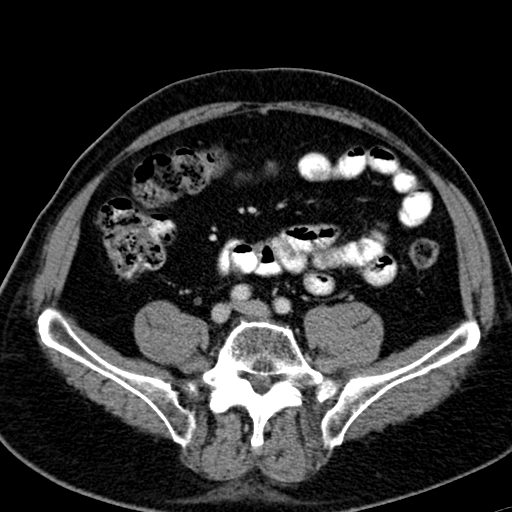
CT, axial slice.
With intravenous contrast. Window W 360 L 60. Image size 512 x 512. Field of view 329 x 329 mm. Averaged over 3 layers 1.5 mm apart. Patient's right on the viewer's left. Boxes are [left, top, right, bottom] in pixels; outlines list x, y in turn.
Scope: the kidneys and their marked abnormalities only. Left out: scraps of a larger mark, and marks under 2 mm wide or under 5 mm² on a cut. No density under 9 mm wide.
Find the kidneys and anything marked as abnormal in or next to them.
The slice lies below the level of the kidneys, by about 3 cm; no kidney tissue is cut.